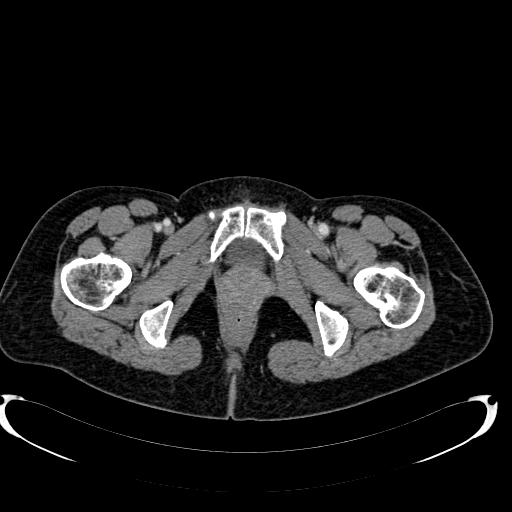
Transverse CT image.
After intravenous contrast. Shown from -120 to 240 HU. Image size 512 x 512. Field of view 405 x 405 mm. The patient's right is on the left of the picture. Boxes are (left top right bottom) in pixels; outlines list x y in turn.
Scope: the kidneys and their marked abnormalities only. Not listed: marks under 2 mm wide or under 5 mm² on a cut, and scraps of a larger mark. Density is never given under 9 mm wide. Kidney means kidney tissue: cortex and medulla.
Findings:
This slice is roughly 21 cm below the level of the kidney and shows no kidney.